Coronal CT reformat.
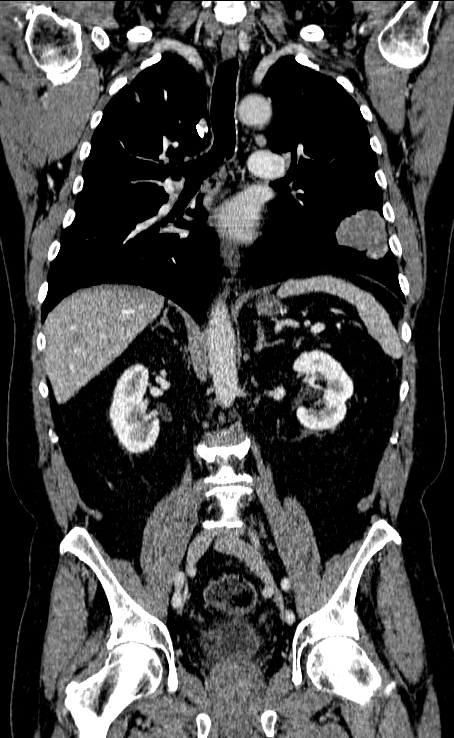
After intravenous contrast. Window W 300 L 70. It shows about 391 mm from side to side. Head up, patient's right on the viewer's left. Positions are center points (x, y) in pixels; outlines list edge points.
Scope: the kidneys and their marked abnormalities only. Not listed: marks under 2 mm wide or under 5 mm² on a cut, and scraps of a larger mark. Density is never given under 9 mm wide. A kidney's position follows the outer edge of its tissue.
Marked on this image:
Right kidney tissue: outline (136, 364) (143, 364) (148, 371) (147, 388) (144, 395) (144, 399) (147, 404) (146, 412) (156, 413) (159, 420) (159, 434) (156, 441) (148, 451) (141, 455) (133, 455) (126, 451) (117, 437) (110, 418) (110, 408) (112, 401) (114, 399) (114, 392) (117, 381) (124, 373) (124, 371). Left kidney tissue: outline (312, 350) (322, 350) (333, 357) (341, 364) (343, 369) (346, 371) (353, 381) (353, 393) (346, 403) (346, 414) (338, 426) (331, 430) (309, 430) (300, 423) (297, 416) (298, 406) (305, 406) (307, 409) (321, 409) (325, 405) (324, 394) (326, 382) (324, 379) (321, 376) (307, 376) (303, 373) (298, 373) (293, 369) (293, 364) (295, 363) (298, 357).
No focal abnormality is marked in either kidney on this image.